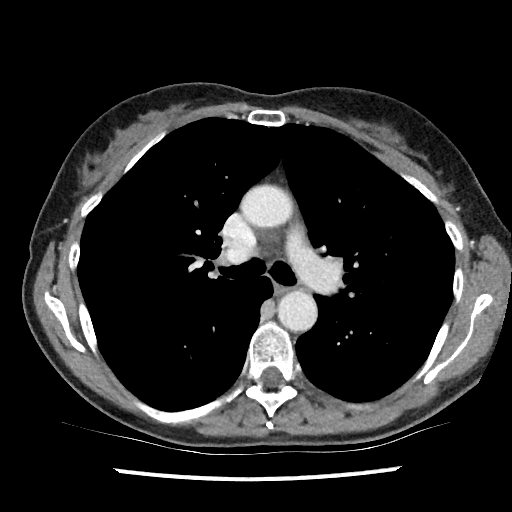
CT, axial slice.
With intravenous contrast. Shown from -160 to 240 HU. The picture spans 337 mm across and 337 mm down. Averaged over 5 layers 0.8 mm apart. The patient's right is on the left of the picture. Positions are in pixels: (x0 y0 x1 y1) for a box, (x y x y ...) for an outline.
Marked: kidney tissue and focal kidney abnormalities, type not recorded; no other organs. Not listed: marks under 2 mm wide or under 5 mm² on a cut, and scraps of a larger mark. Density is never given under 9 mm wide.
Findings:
This slice is roughly 16 cm above the level of the kidneys and shows no kidney.